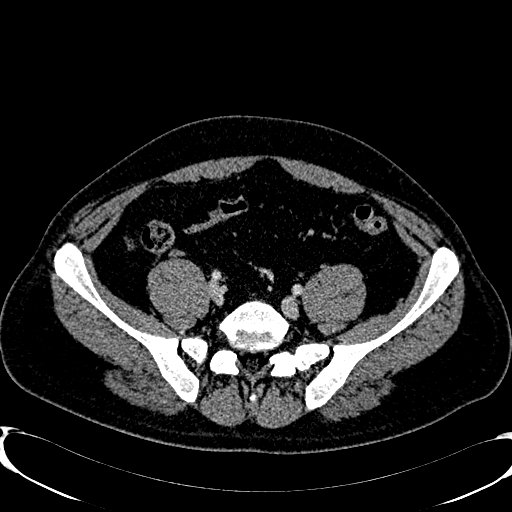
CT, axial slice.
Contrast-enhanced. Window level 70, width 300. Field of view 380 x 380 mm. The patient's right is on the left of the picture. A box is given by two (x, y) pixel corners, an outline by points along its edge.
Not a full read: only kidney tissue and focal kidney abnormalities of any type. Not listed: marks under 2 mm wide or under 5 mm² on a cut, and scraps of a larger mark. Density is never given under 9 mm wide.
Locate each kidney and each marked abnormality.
No kidney is on this slice, which lies roughly 11 cm below the level of the kidneys.